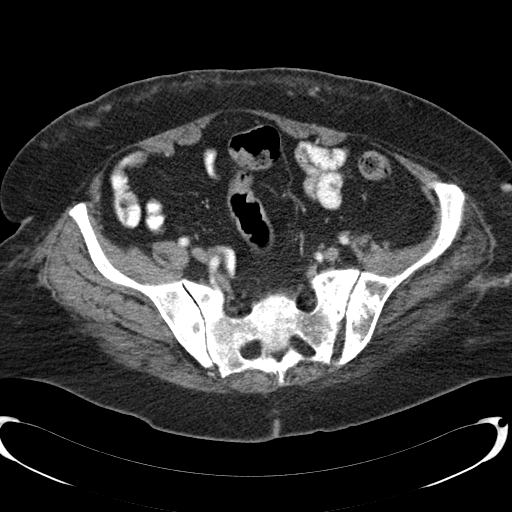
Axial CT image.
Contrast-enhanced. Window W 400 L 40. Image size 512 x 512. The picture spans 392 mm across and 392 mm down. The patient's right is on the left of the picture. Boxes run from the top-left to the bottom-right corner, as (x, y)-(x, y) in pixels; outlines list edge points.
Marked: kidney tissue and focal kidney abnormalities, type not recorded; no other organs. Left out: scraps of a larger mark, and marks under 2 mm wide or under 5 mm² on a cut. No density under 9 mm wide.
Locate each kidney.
The slice lies below the level of the kidneys, by about 10 cm; no kidney tissue is cut.
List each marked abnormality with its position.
None.